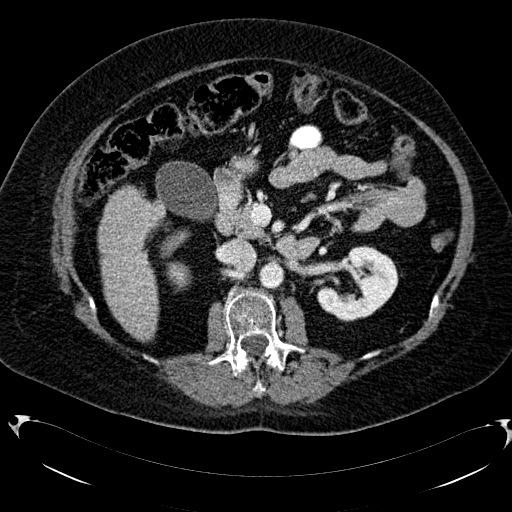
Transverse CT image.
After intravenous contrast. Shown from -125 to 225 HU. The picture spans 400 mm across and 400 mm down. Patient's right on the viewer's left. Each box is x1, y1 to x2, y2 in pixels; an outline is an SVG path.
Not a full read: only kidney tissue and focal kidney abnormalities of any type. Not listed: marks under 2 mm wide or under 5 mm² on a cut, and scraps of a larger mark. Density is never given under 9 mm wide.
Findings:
Right kidney tissue: in two parts, x1=163 y1=231 x2=188 y2=252 and outline M172 266H177L180 270H182L184 273H186L188 275L189 280L188 284L184 285L183 287H179L178 285L173 282L172 275L170 274V270L172 269Z. The left renal parenchyma is at x1=315 y1=245 x2=400 y2=322, cut through its middle third.
No focal abnormality is marked in either kidney on this image.